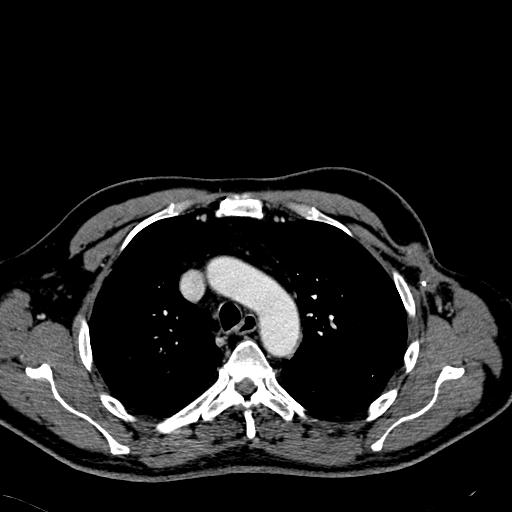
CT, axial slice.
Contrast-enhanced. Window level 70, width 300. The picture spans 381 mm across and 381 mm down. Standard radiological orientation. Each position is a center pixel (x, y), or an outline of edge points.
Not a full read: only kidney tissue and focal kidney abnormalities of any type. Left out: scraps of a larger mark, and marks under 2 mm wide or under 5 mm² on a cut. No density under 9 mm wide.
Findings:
The slice lies above the level of the kidneys, by about 19 cm; no kidney tissue is cut.